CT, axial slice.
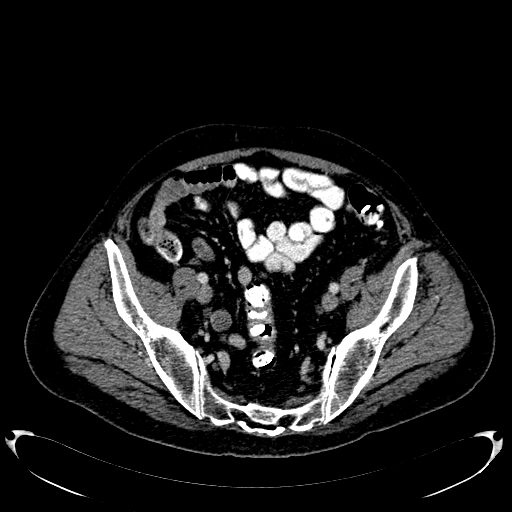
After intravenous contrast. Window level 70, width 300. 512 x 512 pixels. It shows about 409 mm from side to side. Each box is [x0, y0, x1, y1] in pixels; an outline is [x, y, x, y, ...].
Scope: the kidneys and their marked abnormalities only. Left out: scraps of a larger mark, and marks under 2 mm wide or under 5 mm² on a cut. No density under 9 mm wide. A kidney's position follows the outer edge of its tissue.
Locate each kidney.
No kidney is on this slice, which lies roughly 11 cm below the level of the kidneys.
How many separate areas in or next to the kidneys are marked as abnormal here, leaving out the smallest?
None.